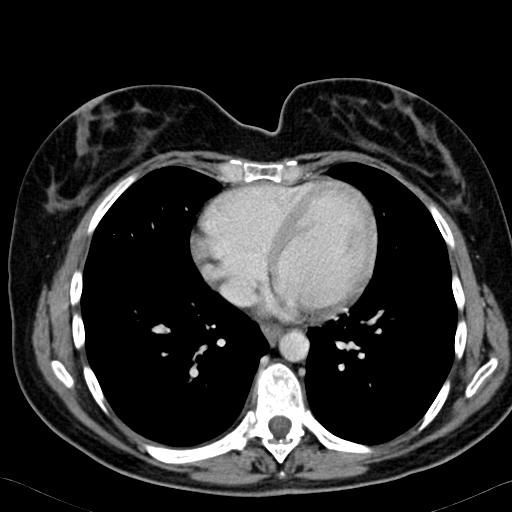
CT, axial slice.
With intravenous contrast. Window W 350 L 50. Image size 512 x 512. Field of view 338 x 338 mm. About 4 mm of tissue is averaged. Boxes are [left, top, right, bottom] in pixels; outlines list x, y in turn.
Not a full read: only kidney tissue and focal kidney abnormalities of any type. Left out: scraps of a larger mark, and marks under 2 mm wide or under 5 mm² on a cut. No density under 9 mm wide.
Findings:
No kidney is on this slice, which lies about 7 cm above the level of the kidneys.